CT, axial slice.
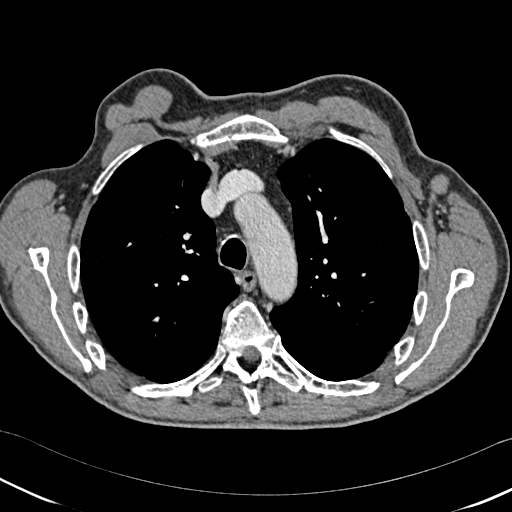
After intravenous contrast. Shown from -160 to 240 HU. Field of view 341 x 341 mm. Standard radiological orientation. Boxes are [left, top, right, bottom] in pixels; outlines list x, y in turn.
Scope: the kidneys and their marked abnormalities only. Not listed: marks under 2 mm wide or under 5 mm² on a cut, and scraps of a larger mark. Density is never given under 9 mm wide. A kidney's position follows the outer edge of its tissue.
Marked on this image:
No kidney is on this slice, which lies about 18 cm above the level of the kidneys.